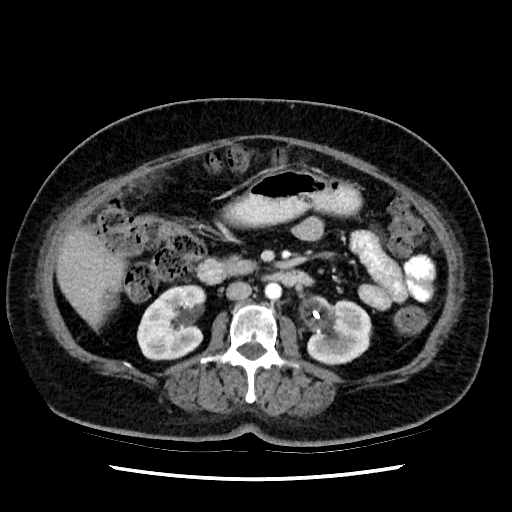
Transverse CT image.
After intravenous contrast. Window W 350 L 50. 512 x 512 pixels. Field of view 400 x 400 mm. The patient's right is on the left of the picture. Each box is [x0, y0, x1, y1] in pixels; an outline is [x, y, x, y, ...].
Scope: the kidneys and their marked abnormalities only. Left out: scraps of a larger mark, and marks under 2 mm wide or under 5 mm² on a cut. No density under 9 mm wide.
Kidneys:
Right kidney [135, 283, 207, 362], cut through its interpolar region. The left renal parenchyma is at [306, 299, 375, 366], at the level of its interpolar region.
No focal abnormality is recorded in either kidney on this cut.